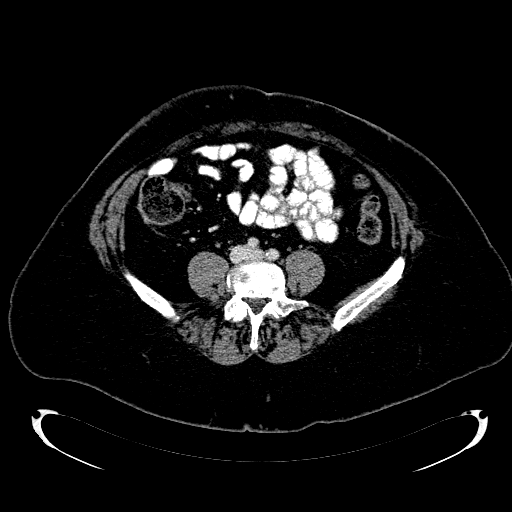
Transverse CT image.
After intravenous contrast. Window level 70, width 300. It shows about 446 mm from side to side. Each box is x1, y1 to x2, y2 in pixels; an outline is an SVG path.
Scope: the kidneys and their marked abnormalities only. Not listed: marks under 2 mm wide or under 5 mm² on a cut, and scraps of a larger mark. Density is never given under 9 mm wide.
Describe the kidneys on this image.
This slice is roughly 3 cm below the level of the kidneys and shows no kidney.